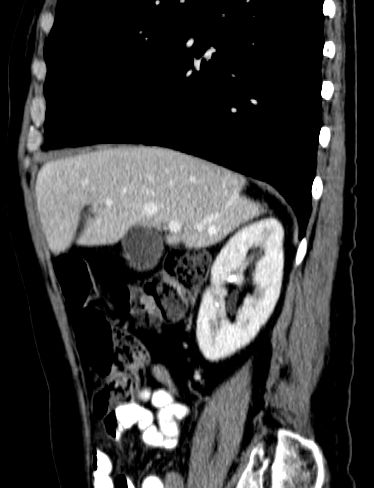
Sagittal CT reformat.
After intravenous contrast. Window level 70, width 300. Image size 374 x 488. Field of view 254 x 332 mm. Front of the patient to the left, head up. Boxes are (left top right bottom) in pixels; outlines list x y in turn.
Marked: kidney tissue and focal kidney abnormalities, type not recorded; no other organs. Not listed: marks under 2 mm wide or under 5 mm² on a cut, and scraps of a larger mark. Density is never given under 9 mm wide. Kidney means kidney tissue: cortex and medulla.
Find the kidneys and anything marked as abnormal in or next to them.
Right kidney tissue: outline (268 217 274 217 279 221 284 236 282 287 276 307 267 322 260 328 254 339 250 343 230 357 223 358 218 361 209 360 204 356 200 350 197 341 197 318 199 307 205 292 211 282 212 268 215 260 226 243 239 230 254 221).
The right kidney shows no marked focal abnormality here.